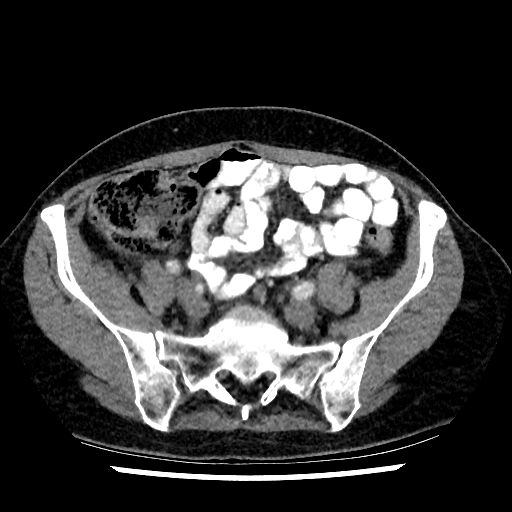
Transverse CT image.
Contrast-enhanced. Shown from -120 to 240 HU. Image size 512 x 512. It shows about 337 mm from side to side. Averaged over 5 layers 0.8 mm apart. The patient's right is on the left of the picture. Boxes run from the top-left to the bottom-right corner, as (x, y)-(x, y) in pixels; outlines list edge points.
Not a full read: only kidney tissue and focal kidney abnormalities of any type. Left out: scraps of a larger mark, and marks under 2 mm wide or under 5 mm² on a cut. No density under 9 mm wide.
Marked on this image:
The slice lies below the level of the kidneys, by about 8 cm; no kidney tissue is cut.